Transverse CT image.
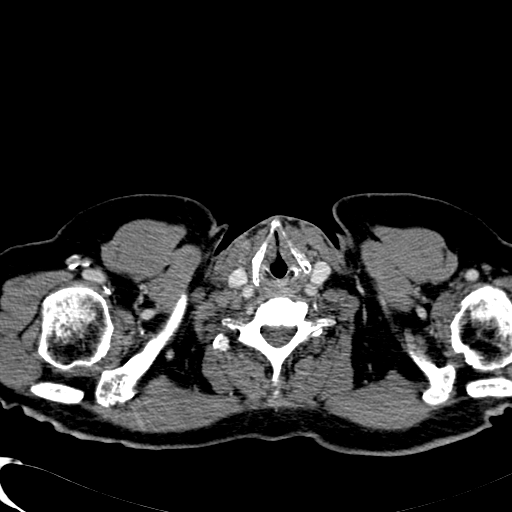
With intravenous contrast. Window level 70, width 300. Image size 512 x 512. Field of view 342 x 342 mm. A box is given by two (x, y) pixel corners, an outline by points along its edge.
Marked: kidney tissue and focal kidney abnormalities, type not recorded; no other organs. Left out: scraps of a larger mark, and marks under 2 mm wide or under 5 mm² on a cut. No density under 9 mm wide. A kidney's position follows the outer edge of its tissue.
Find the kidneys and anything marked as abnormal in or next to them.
The slice lies above the level of the kidneys, by about 29 cm; no kidney tissue is cut.